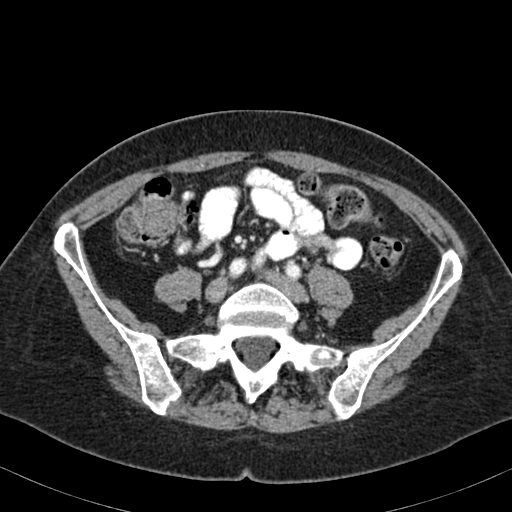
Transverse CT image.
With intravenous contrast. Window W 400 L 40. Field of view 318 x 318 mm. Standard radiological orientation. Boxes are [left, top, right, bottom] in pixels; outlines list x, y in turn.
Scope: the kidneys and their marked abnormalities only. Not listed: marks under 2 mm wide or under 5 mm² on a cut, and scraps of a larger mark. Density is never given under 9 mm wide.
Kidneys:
This slice is about 7 cm below the level of the kidneys and shows no kidney.